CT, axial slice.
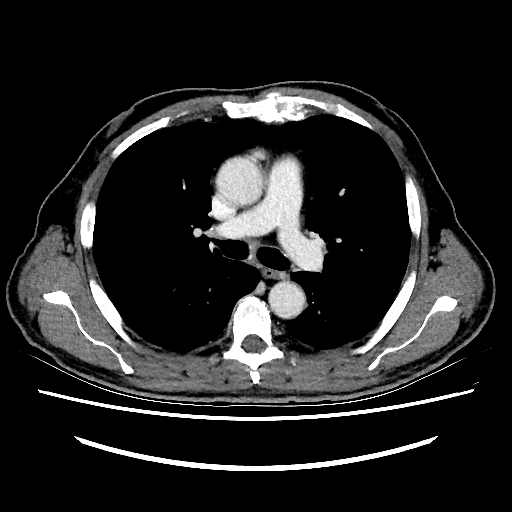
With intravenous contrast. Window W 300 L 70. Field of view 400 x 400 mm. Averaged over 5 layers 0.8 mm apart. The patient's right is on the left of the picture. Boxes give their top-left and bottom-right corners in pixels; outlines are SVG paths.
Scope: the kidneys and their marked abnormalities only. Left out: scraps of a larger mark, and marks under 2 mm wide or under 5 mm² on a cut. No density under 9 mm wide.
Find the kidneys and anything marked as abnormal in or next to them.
This slice is about 13 cm above the level of the kidneys and shows no kidney.